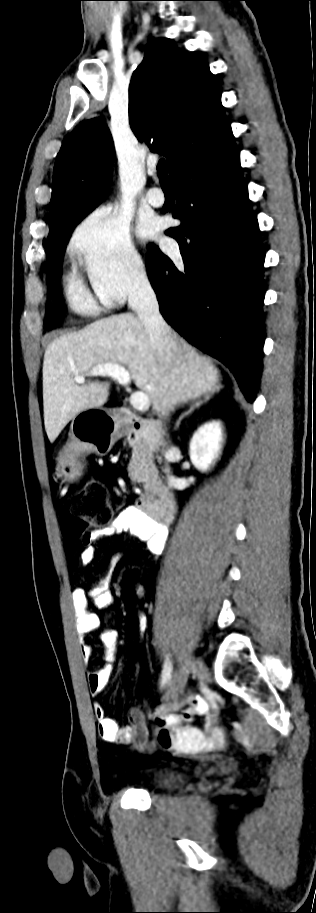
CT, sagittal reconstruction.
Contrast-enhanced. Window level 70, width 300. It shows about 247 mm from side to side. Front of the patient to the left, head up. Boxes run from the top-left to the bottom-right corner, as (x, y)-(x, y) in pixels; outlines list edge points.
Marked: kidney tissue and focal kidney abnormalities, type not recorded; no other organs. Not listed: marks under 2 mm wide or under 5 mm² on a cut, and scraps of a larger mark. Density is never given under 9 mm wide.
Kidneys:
Right kidney tissue: (187, 418)-(226, 472).
No focal lesion is recorded in the right kidney on this cut.